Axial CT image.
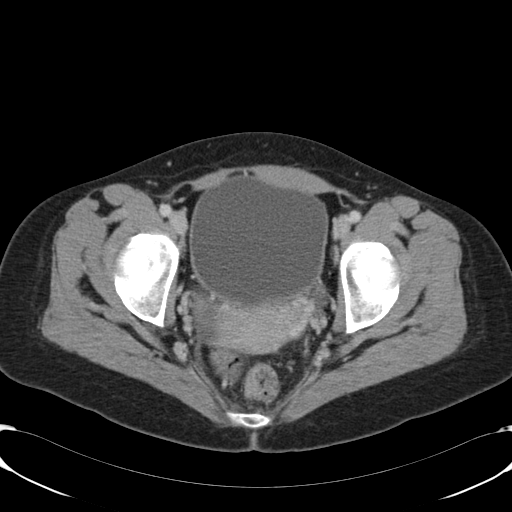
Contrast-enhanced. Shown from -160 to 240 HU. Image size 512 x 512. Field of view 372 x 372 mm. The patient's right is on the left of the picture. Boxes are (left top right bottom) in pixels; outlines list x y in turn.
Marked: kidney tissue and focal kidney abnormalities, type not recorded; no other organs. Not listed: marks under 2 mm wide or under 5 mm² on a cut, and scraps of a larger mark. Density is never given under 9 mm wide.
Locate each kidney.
This slice is roughly 13 cm below the level of the kidneys and shows no kidney.
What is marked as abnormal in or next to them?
None.